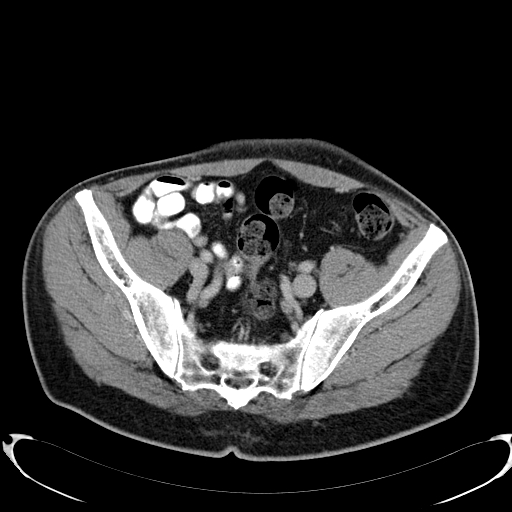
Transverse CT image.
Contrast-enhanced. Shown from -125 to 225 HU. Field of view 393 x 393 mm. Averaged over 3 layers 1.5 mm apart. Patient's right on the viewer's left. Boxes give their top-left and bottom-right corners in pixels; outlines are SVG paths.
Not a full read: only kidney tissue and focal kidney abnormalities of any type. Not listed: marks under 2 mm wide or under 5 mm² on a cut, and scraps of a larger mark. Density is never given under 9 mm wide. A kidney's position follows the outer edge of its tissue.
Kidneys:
This slice is roughly 9 cm below the level of the kidneys and shows no kidney.